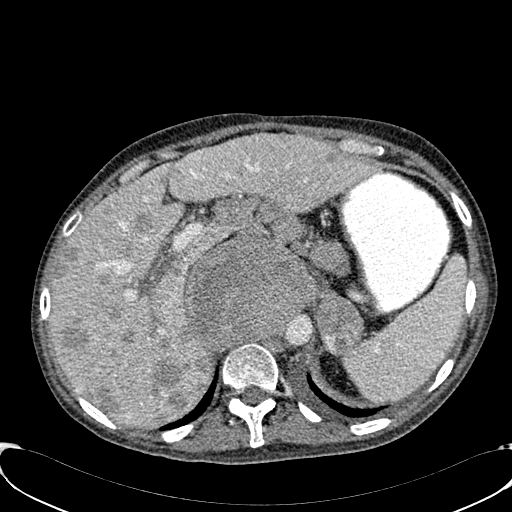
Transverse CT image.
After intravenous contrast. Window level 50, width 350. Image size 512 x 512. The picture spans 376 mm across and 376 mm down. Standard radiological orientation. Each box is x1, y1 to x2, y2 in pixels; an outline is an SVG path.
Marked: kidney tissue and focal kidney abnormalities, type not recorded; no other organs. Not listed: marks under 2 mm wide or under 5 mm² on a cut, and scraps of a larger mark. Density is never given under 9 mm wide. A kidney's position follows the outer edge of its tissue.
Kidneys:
No kidney is on this slice, which lies less than 3 cm above the level of the kidneys.